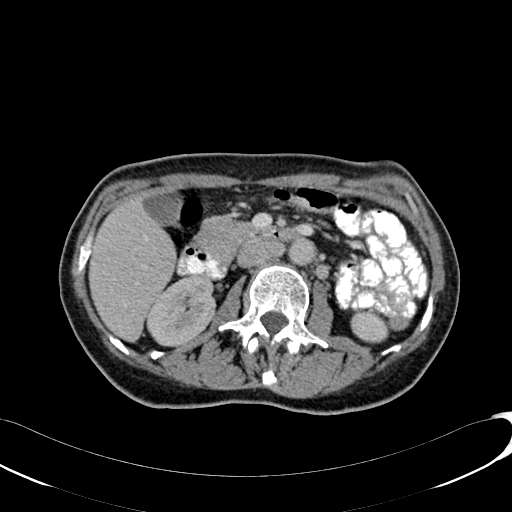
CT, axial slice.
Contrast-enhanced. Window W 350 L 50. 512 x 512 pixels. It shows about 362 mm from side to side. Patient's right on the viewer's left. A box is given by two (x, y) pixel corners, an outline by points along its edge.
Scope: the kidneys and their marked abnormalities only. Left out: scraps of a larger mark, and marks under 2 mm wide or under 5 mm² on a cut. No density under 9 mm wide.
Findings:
Right kidney tissue: outline (195, 275) (200, 276) (212, 285) (212, 296) (215, 299) (215, 308) (212, 318) (203, 331) (191, 342) (178, 346) (168, 346) (160, 344) (154, 339) (149, 330) (149, 316) (152, 308) (161, 294) (168, 287) (172, 286) (175, 282) (181, 279). Left kidney tissue: outline (359, 311) (369, 311) (370, 313) (379, 315) (381, 318) (385, 320) (386, 326) (388, 327) (389, 330) (388, 338) (385, 341) (381, 342) (380, 344) (369, 344) (368, 342) (362, 341) (360, 338) (356, 337) (351, 328) (351, 317) (352, 314) (358, 313), cut through its lower pole.
No focal abnormality is recorded in either kidney on this cut.